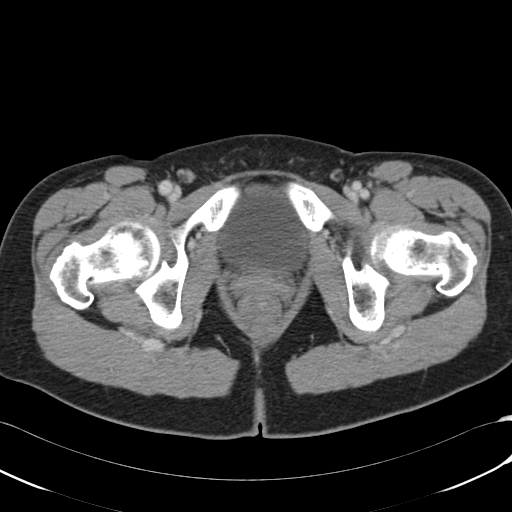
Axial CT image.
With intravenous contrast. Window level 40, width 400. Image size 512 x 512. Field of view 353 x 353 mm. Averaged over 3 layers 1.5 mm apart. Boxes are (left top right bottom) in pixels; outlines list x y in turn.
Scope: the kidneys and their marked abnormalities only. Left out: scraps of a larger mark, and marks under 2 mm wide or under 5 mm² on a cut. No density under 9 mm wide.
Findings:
No kidney is on this slice, which lies about 18 cm below the level of the kidneys.